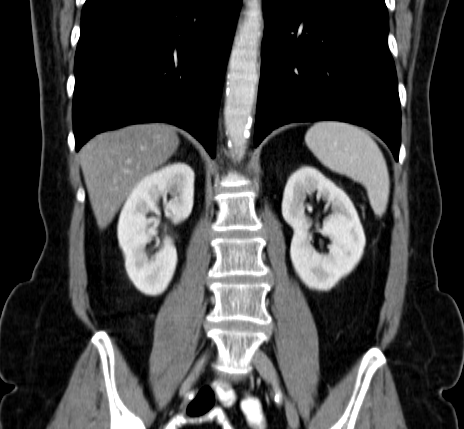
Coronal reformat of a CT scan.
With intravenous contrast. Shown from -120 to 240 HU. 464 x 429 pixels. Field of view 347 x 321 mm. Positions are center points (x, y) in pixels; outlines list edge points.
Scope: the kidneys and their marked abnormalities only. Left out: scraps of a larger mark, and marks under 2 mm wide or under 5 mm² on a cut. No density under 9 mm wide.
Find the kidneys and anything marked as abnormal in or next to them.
Right kidney tissue: outline (176, 162) (185, 163) (190, 166) (193, 170) (193, 207) (189, 216) (186, 219) (177, 224) (172, 224) (172, 212) (166, 210) (164, 203) (165, 201) (169, 201) (172, 197) (168, 193) (164, 193) (159, 198) (158, 203) (149, 212) (147, 216) (147, 224) (145, 228) (150, 236) (150, 240) (146, 244) (147, 252) (153, 257) (160, 250) (164, 240) (170, 239) (173, 241) (176, 249) (177, 265) (171, 281) (165, 292) (155, 296) (145, 295) (139, 291) (127, 274) (125, 268) (125, 256) (119, 245) (117, 231) (118, 221) (125, 201) (133, 189) (147, 175) (171, 163). Left kidney tissue: outline (303, 166) (310, 166) (318, 169) (325, 176) (335, 182) (344, 190) (356, 208) (366, 236) (366, 244) (363, 254) (354, 270) (347, 276) (342, 278) (337, 285) (329, 291) (312, 290) (305, 286) (298, 276) (291, 260) (290, 249) (294, 232) (283, 217) (281, 205) (284, 196) (284, 189) (288, 179) (296, 170).
No focal abnormality is marked in either kidney on this image.